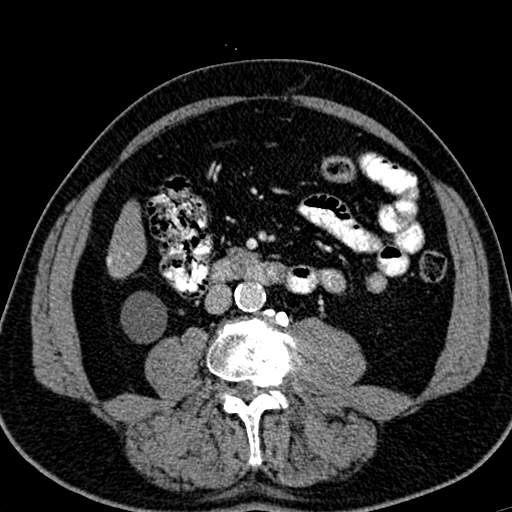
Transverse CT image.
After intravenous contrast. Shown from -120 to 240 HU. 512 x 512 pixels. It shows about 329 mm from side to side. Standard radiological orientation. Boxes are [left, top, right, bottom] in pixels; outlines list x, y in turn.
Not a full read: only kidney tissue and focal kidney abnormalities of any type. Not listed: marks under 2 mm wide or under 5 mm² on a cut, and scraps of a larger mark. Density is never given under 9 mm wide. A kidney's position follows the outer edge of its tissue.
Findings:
No right kidney tissue is outlined on this cut, only the abnormality. No left kidney on this image.
- Abnormality of the right kidney, 34 x 30 mm, at [120, 291, 168, 344]; attenuation near 10 HU, near water density.